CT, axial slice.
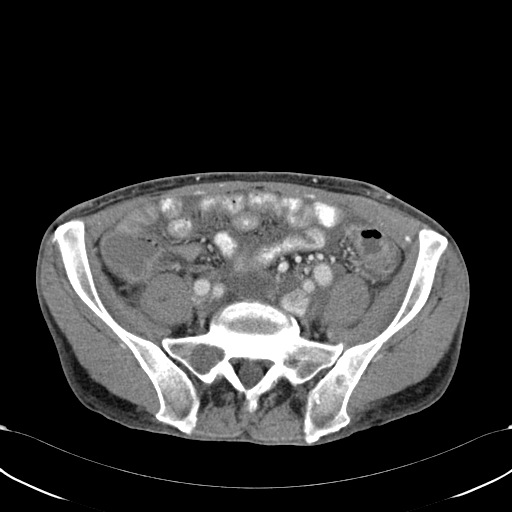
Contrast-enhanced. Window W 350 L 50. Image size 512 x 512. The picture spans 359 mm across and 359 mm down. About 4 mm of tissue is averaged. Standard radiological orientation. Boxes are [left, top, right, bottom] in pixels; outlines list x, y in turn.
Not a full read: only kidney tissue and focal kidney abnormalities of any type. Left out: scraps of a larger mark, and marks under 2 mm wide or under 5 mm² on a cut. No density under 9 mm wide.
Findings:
The slice lies below the level of the kidney, by about 5 cm; no kidney tissue is cut.